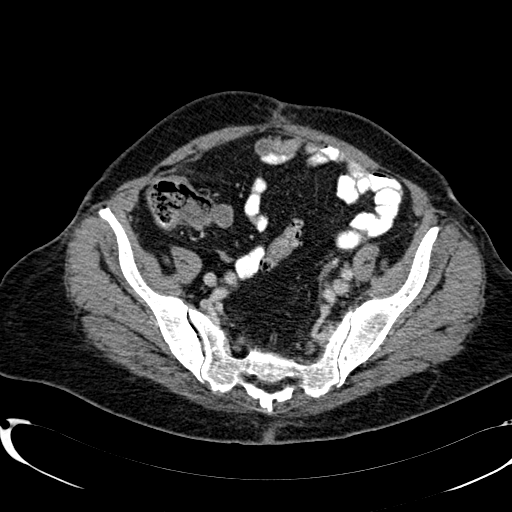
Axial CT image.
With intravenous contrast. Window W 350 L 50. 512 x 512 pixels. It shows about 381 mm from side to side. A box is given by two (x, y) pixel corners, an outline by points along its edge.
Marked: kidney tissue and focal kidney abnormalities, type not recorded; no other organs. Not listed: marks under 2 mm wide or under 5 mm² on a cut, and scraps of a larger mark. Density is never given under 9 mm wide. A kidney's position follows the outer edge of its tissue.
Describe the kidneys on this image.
The slice lies below the level of the kidneys, by about 8 cm; no kidney tissue is cut.